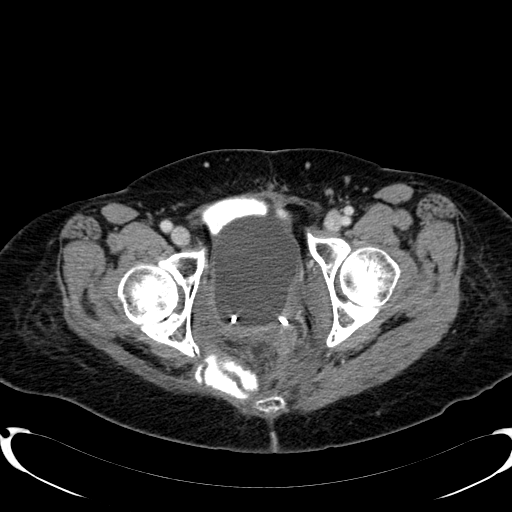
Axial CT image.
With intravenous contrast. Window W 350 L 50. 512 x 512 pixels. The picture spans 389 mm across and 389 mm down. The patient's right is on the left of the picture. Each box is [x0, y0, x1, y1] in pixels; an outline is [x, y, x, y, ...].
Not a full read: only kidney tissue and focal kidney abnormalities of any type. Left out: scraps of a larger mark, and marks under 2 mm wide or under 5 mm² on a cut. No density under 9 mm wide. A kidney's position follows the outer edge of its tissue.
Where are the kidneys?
The slice lies below the level of the kidneys, by roughly 18 cm; no kidney tissue is cut.
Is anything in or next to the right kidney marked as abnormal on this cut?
No.
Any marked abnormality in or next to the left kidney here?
No.